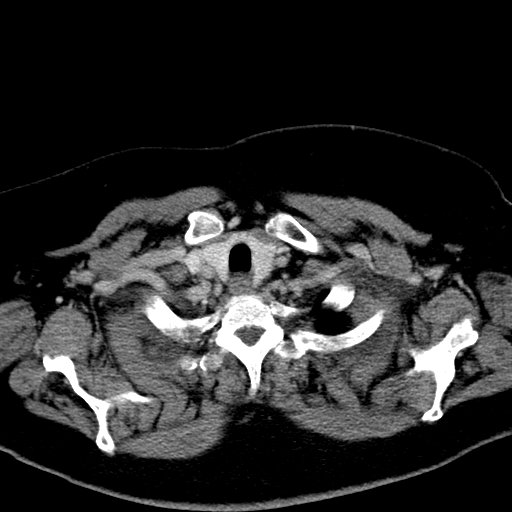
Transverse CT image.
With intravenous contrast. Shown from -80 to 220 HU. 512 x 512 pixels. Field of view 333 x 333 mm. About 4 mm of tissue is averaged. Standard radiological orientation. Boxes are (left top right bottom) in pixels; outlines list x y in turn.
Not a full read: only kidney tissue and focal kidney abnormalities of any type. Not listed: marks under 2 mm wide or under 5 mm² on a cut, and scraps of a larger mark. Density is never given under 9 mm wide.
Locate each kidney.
No kidney is on this slice, which lies roughly 23 cm above the level of the kidneys.
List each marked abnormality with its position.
None.